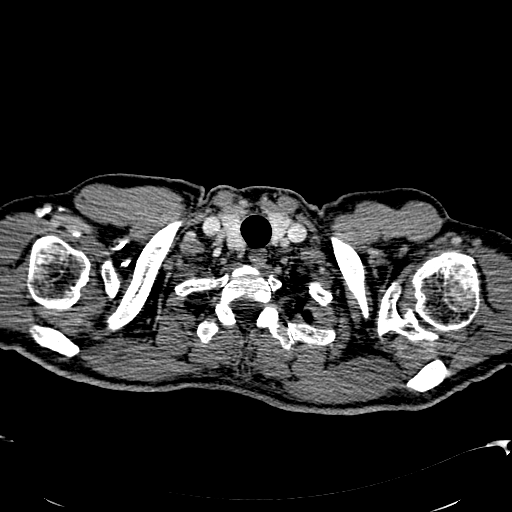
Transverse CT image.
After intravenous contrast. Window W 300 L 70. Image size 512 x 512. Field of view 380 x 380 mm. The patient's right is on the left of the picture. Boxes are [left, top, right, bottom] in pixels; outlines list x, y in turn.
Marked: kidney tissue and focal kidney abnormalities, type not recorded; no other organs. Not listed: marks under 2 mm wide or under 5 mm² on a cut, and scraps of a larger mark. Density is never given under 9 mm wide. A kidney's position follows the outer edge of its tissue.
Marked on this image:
No kidney is on this slice, which lies about 26 cm above the level of the kidneys.